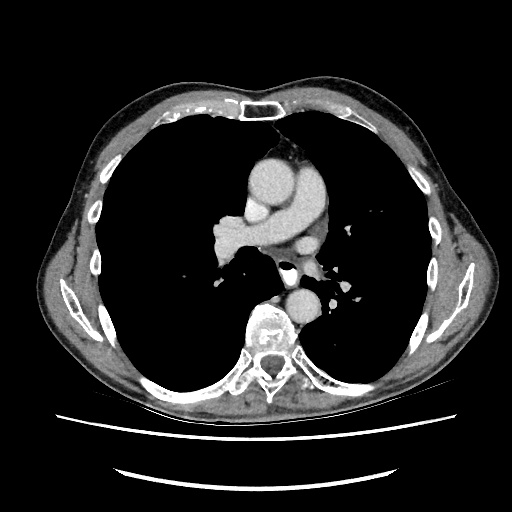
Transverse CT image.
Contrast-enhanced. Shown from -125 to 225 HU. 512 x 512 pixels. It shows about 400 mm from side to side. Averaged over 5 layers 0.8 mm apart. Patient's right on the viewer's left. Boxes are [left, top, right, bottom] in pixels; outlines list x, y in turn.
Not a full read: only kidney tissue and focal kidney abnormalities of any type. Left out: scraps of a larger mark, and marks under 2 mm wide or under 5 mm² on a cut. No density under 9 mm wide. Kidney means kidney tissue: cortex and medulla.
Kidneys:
This slice is about 14 cm above the level of the kidneys and shows no kidney.